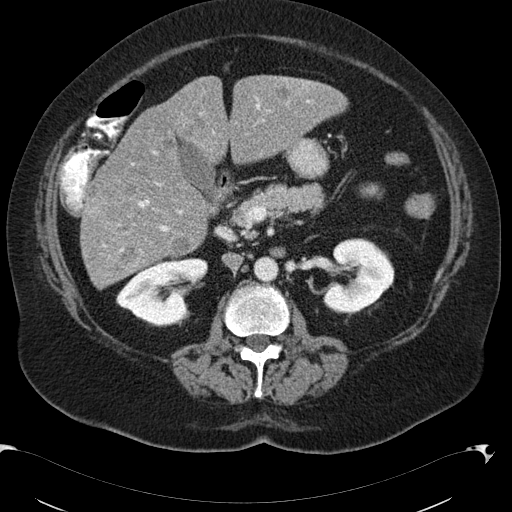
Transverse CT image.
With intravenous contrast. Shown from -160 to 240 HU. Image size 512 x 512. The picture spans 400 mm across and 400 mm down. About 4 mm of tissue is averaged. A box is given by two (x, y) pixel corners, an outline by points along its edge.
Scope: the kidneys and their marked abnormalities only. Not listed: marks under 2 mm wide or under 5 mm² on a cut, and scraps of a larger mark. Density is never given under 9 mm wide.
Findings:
Right kidney tissue: (115, 258)-(209, 327). Left kidney (323, 237)-(396, 314), at the level of its interpolar region.
No focal abnormality is recorded in either kidney on this cut.